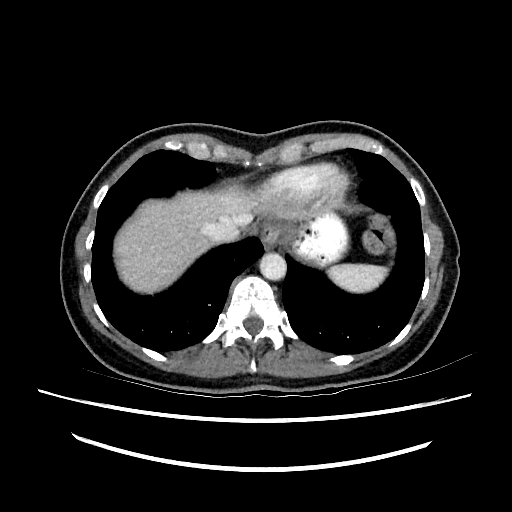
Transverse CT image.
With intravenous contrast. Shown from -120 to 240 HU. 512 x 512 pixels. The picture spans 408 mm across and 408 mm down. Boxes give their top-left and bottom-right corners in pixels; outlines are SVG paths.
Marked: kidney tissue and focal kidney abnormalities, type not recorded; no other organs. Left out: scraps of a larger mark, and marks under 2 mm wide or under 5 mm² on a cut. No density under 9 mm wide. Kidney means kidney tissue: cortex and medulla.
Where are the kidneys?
This slice is less than 3 cm above the level of the kidneys and shows no kidney.
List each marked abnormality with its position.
None.